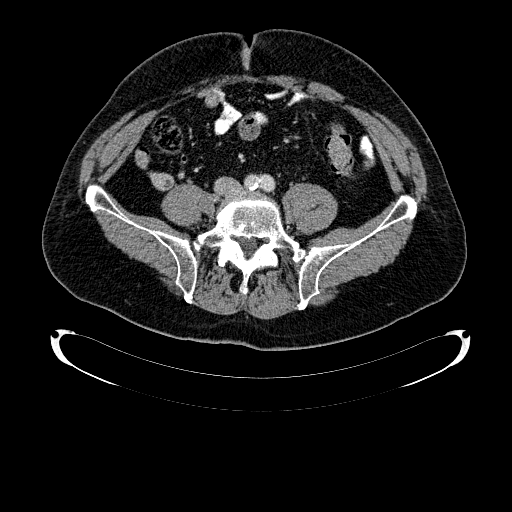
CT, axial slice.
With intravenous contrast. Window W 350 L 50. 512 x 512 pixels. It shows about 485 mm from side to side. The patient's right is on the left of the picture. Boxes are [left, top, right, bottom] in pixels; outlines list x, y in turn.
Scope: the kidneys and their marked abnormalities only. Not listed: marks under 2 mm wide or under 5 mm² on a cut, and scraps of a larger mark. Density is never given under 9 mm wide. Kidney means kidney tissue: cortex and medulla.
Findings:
No kidney is on this slice, which lies roughly 3 cm below the level of the kidneys.